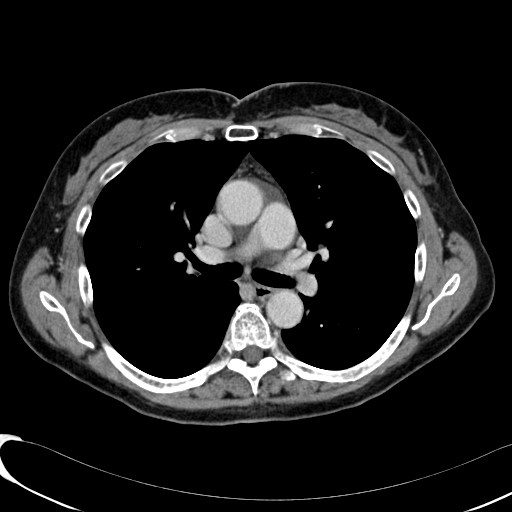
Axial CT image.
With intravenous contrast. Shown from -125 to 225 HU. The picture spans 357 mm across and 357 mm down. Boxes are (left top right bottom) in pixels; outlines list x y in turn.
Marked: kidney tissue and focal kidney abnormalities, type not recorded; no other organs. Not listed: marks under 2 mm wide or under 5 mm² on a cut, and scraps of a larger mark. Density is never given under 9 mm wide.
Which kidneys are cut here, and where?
No kidney is on this slice, which lies about 16 cm above the level of the kidneys.
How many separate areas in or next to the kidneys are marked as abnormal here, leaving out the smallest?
None.